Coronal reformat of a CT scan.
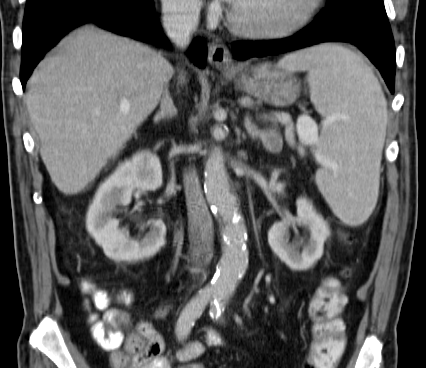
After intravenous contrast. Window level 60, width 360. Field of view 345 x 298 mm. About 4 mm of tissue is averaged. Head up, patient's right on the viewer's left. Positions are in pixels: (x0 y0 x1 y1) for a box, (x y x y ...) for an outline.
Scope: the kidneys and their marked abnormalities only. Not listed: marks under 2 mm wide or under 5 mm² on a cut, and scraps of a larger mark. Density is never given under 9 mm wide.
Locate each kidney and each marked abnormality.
Right kidney tissue: outline (142 149 149 150 162 164 162 182 160 186 155 189 134 189 130 191 129 194 131 201 119 205 117 207 115 213 119 219 118 221 120 225 129 232 128 234 131 237 140 237 145 235 146 231 150 228 153 222 159 219 165 224 166 236 164 239 163 246 154 255 131 262 122 262 105 255 88 232 86 217 90 204 97 193 98 187 120 162 128 160 136 151). Left kidney tissue: outline (301 197 307 198 313 204 316 211 326 221 330 228 330 235 325 243 323 254 314 267 305 272 294 272 280 261 273 252 268 242 268 231 276 221 292 218 297 214 297 201).
No focal abnormality is marked in either kidney on this image.